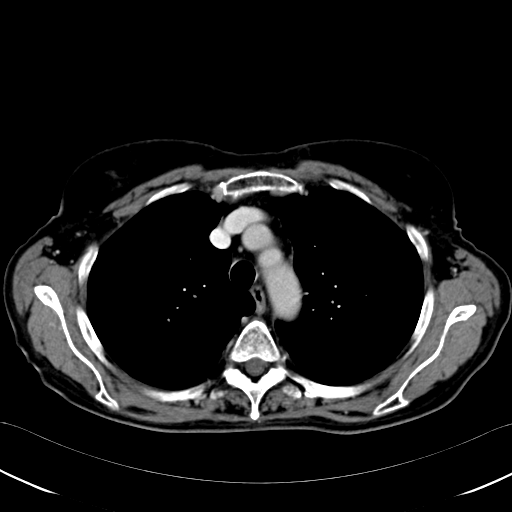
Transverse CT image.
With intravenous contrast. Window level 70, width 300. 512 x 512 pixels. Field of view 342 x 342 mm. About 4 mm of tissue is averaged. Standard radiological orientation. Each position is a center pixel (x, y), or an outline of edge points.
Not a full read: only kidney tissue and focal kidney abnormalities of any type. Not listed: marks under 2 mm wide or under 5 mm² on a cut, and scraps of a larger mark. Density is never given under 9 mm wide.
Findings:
The slice lies above the level of the kidneys, by about 20 cm; no kidney tissue is cut.